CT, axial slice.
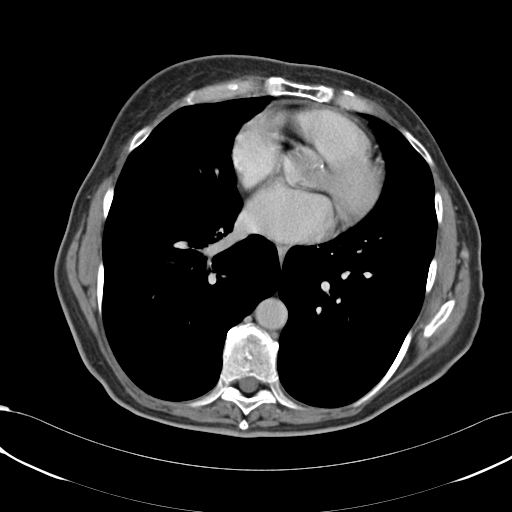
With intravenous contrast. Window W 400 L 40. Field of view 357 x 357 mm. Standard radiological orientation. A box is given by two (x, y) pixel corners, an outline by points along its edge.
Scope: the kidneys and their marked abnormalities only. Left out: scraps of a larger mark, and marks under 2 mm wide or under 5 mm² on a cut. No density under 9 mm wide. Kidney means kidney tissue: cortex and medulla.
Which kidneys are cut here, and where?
No kidney is on this slice, which lies about 13 cm above the level of the kidneys.
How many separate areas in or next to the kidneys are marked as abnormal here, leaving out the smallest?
None.